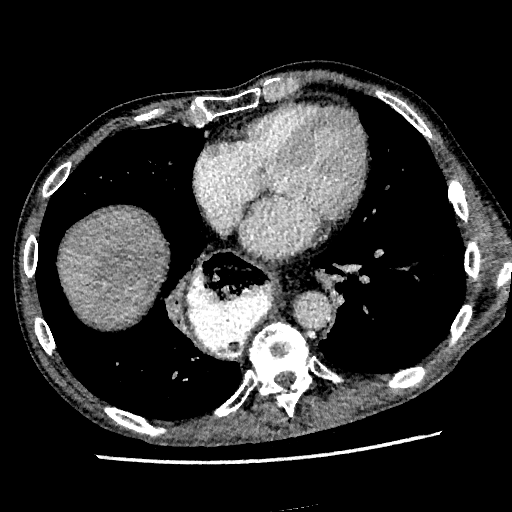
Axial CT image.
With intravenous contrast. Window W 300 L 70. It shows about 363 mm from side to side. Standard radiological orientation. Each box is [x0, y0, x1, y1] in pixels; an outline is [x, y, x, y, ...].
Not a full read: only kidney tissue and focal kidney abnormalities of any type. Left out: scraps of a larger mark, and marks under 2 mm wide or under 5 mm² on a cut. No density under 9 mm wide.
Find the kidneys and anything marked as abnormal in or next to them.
This slice is roughly 5 cm above the level of the kidneys and shows no kidney.